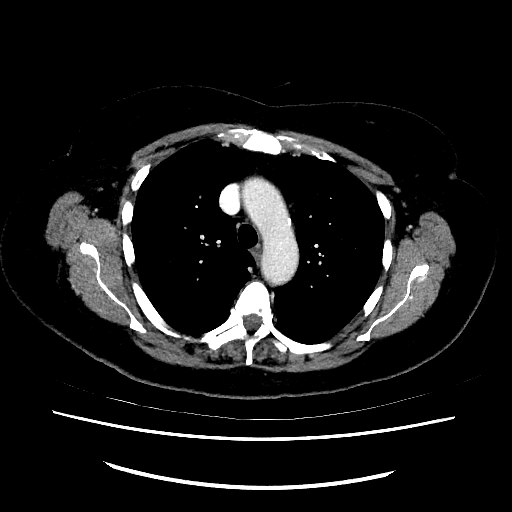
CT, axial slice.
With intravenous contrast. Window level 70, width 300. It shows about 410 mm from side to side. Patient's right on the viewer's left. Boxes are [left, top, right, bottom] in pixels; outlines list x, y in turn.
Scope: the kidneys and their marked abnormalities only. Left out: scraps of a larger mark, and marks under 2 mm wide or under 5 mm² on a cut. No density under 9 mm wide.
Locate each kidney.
The slice lies above the level of the kidneys, by roughly 17 cm; no kidney tissue is cut.
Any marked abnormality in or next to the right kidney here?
No.
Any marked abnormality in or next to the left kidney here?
No.